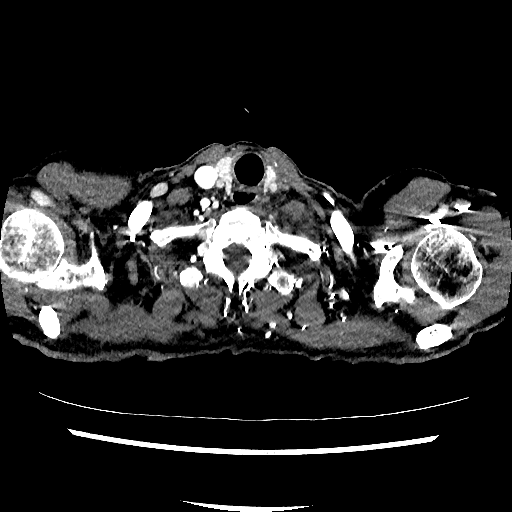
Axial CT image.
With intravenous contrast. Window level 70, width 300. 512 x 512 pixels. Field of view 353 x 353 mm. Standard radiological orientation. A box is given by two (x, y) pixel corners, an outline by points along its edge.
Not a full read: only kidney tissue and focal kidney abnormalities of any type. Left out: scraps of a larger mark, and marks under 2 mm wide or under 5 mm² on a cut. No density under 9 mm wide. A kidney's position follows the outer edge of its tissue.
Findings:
This slice is about 24 cm above the level of the kidneys and shows no kidney.